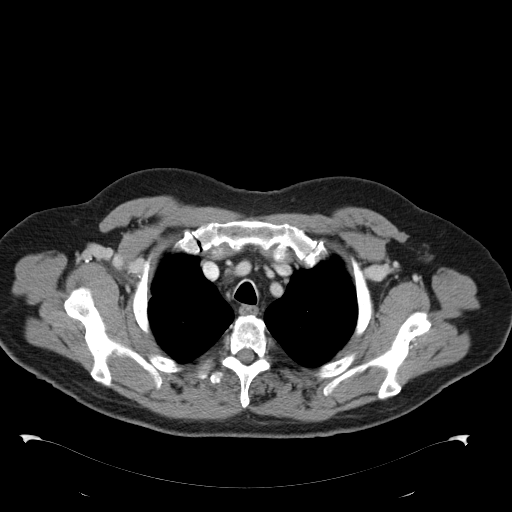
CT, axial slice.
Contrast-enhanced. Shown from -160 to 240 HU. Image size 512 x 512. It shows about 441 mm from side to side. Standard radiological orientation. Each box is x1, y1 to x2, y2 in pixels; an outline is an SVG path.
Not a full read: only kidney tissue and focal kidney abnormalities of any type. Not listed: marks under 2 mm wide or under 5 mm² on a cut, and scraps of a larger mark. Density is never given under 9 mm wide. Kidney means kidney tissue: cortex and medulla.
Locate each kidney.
The slice lies above the level of the kidneys, by about 21 cm; no kidney tissue is cut.
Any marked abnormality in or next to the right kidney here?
No.
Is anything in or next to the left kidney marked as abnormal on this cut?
No.